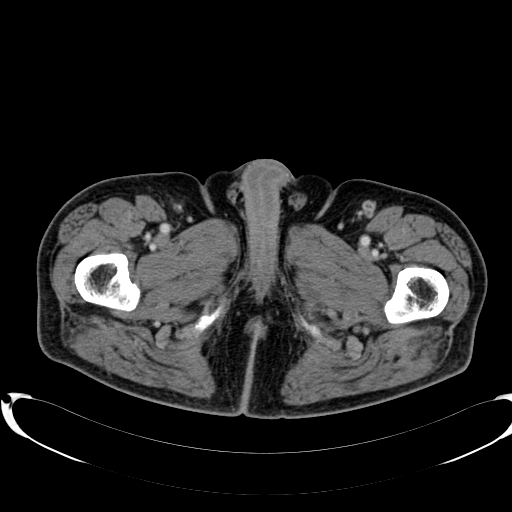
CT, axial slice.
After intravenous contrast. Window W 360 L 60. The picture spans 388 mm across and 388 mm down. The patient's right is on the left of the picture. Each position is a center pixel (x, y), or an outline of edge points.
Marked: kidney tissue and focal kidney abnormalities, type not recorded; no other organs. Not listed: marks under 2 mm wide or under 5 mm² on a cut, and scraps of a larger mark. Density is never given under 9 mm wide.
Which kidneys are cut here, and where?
The slice lies below the level of the kidneys, by about 22 cm; no kidney tissue is cut.
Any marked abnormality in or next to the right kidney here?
No.
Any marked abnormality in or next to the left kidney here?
No.